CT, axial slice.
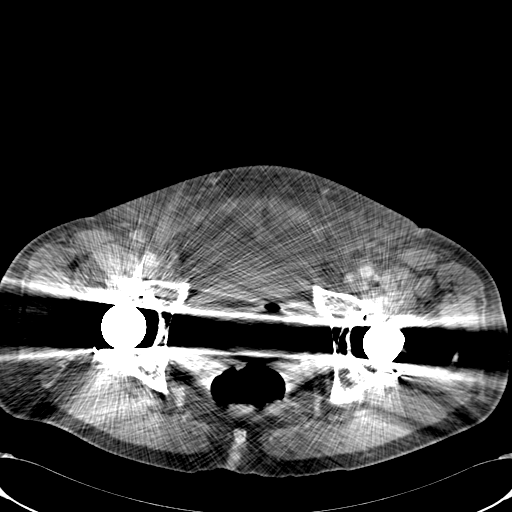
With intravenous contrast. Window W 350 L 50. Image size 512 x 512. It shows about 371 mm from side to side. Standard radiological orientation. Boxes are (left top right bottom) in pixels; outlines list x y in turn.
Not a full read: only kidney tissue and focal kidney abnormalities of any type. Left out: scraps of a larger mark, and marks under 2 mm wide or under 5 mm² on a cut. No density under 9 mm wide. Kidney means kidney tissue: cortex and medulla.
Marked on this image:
The slice lies below the level of the kidneys, by roughly 15 cm; no kidney tissue is cut.